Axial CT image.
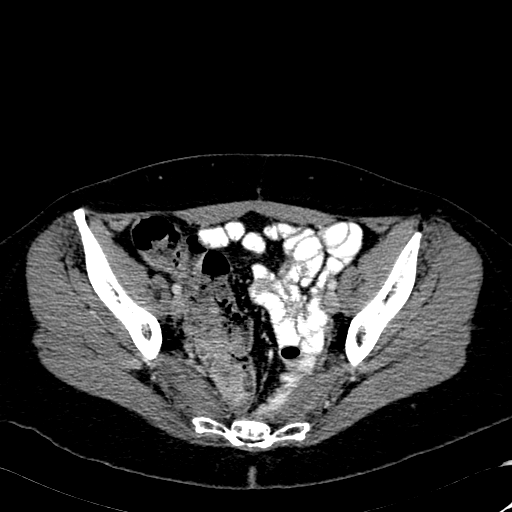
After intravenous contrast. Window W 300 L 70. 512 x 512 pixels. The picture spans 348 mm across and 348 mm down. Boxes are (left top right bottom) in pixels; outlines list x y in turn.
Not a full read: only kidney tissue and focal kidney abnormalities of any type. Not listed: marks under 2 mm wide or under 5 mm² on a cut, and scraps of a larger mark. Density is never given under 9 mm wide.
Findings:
This slice is roughly 8 cm below the level of the kidneys and shows no kidney.